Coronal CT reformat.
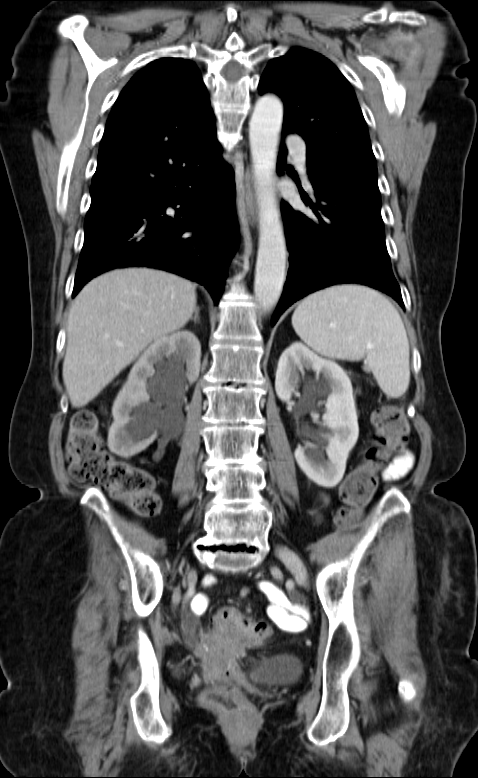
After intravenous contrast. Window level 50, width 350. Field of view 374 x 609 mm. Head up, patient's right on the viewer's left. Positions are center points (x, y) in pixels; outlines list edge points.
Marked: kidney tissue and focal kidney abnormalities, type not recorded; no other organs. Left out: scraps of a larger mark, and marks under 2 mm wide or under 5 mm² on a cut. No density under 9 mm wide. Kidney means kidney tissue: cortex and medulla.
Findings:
Right kidney tissue: outline (184, 329) (193, 333) (198, 339) (201, 346) (201, 364) (198, 378) (196, 381) (187, 381) (188, 377) (185, 372) (187, 370) (180, 358) (164, 358) (160, 362) (153, 375) (153, 378) (149, 381) (147, 386) (149, 399) (142, 406) (133, 410) (130, 413) (130, 419) (127, 428) (127, 432) (130, 437) (141, 439) (146, 437) (153, 431) (157, 431) (157, 437) (145, 450) (142, 450) (138, 454) (135, 454) (130, 458) (119, 457) (116, 454) (114, 454) (108, 446) (108, 433) (111, 425) (112, 409) (117, 395) (139, 357) (153, 342) (157, 339) (160, 339) (168, 335) (172, 335). Left kidney tissue: outline (295, 342) (303, 343) (306, 347) (316, 354) (324, 358) (329, 358) (334, 362) (337, 362) (350, 377) (352, 391) (355, 396) (356, 410) (358, 412) (359, 436) (355, 446) (350, 452) (349, 457) (347, 459) (344, 476) (334, 488) (322, 488) (311, 481) (300, 468) (295, 458) (295, 450) (298, 446) (303, 446) (307, 453) (312, 455) (319, 461) (325, 461) (328, 457) (326, 446) (328, 438) (332, 436) (329, 434) (330, 430) (324, 423) (324, 413) (326, 411) (329, 390) (326, 386) (323, 376) (321, 374) (315, 373) (313, 370) (307, 370) (300, 379) (297, 392) (294, 393) (288, 401) (281, 400) (276, 393) (276, 372) (281, 354) (291, 343).
No lesion is recorded in either kidney on this cut.